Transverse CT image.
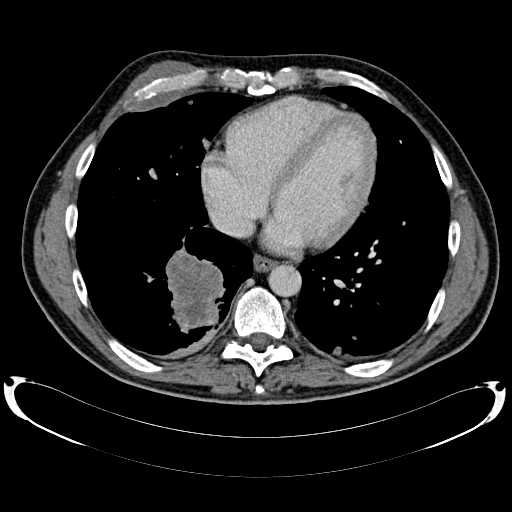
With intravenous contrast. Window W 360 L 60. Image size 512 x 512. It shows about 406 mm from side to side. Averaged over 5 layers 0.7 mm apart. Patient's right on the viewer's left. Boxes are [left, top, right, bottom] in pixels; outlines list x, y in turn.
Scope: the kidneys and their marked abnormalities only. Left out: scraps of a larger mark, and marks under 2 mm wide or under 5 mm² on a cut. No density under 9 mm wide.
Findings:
No kidney is on this slice, which lies about 9 cm above the level of the kidneys.